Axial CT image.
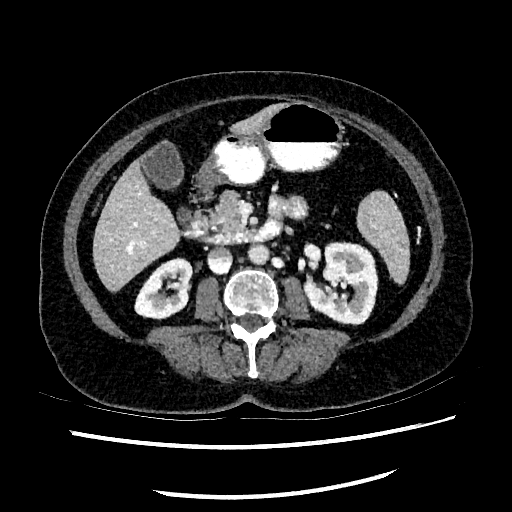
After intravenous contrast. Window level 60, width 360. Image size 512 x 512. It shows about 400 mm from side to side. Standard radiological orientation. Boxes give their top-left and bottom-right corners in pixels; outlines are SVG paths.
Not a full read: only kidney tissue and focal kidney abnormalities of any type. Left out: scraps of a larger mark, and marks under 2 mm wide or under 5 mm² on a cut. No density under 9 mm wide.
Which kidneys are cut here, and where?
Right kidney x1=133 y1=256 x2=194 y2=321. Left kidney tissue: x1=303 y1=240 x2=380 y2=326; the slice crosses its mid portion.
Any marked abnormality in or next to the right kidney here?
None to list on this cut.
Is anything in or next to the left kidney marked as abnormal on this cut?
No. No focal abnormality is marked in the left kidney on this image.